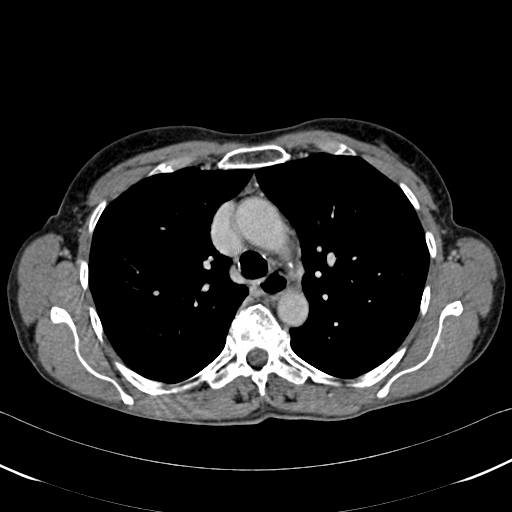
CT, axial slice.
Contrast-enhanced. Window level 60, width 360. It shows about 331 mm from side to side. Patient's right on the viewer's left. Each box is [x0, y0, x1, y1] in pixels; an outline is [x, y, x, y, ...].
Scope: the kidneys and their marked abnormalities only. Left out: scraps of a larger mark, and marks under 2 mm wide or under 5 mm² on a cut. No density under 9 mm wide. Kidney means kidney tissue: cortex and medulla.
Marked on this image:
This slice is about 17 cm above the level of the kidneys and shows no kidney.